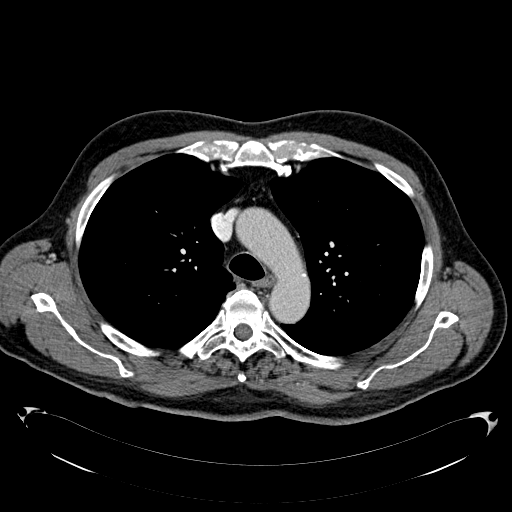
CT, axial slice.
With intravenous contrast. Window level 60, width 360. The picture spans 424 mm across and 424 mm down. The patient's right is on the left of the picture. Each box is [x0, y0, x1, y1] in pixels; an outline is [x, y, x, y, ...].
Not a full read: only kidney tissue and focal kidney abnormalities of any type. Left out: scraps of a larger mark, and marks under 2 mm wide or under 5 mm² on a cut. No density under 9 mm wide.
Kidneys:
This slice is about 20 cm above the level of the kidney and shows no kidney.